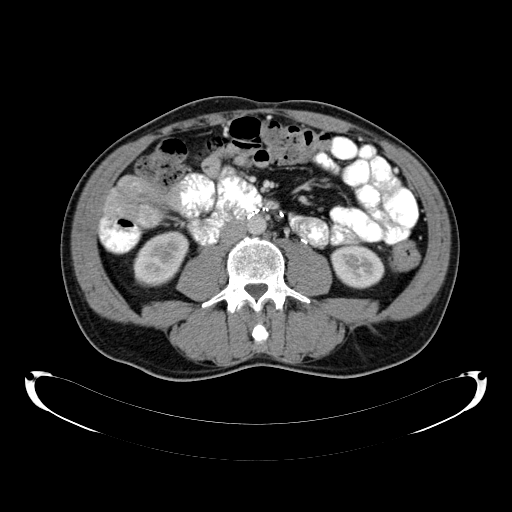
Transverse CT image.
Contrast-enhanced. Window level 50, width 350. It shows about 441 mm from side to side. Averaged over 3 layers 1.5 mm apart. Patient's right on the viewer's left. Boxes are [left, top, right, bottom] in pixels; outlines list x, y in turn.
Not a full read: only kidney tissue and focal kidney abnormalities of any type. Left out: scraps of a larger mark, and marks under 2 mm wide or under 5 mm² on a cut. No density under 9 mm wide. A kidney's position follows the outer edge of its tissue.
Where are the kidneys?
Right kidney tissue: [132, 230, 190, 288]; the slice crosses its lower pole. The left renal parenchyma is at [330, 244, 386, 290]; the slice crosses its lower pole.
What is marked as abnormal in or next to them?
The left kidney shows no marked focal abnormality here.